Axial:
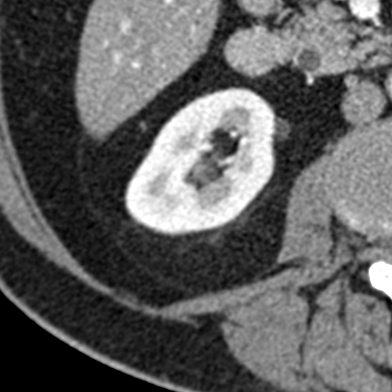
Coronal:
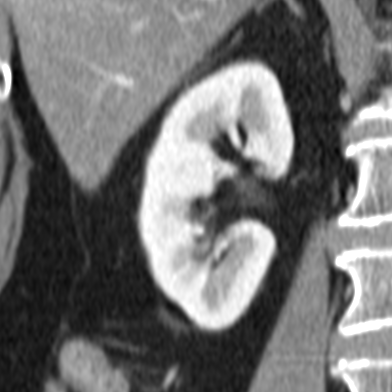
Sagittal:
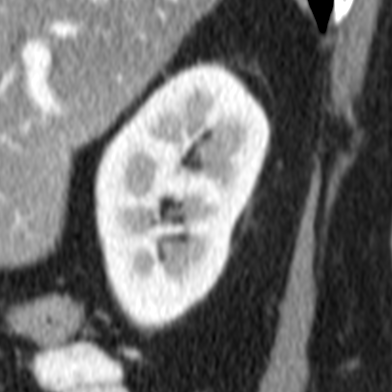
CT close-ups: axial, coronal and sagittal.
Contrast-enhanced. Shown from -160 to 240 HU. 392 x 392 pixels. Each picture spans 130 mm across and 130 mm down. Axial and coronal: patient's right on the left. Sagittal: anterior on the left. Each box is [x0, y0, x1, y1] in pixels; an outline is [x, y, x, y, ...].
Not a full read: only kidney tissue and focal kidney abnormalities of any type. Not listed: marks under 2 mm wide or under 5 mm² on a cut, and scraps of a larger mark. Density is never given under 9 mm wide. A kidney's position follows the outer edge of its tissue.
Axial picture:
Right kidney [121, 86, 278, 237].
The right kidney shows no marked lesion here.
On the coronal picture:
Right kidney [138, 61, 297, 333].
The right kidney shows no marked lesion here.
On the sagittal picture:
The right renal parenchyma is at [92, 62, 274, 327].
No lesion is recorded in the right kidney on this cut.